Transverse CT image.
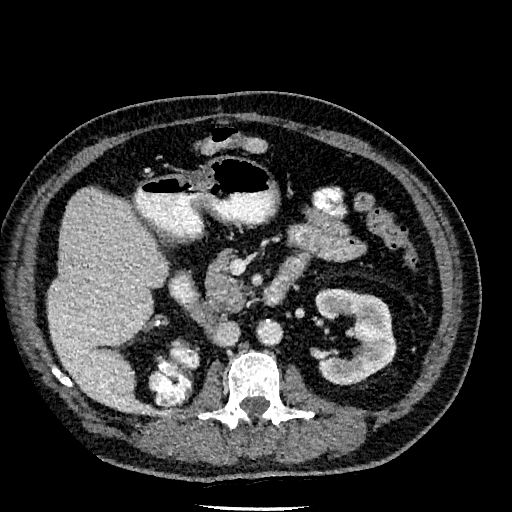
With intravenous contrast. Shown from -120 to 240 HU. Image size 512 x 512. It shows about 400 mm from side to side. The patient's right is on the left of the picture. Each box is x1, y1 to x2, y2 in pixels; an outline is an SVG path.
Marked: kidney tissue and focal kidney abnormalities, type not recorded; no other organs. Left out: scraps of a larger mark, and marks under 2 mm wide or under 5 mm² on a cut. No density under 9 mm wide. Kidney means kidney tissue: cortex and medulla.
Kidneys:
The right kidney is absent. Left kidney x1=314 y1=287 x2=397 y2=386, at the level of its mid portion.
No lesion is recorded in the left kidney on this cut.